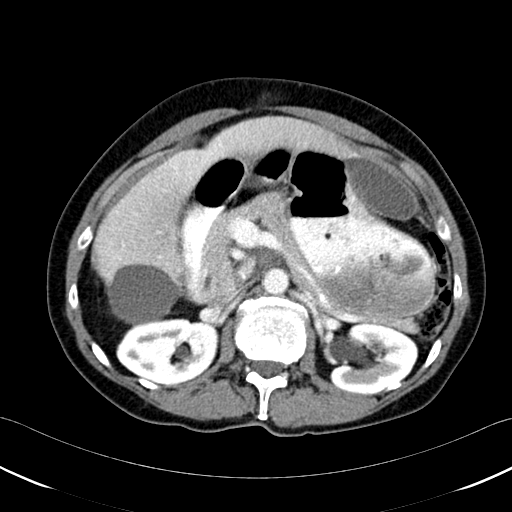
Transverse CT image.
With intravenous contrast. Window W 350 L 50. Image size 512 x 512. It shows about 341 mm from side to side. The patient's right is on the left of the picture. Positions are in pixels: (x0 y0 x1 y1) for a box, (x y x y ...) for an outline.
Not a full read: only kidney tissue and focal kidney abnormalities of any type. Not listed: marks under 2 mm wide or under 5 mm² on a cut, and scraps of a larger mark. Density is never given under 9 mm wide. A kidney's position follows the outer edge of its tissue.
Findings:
Right kidney tissue: (116 317 219 386). The left renal parenchyma is at (330 322 419 396), at the level of its mid portion.
No focal abnormality is marked in either kidney on this image.